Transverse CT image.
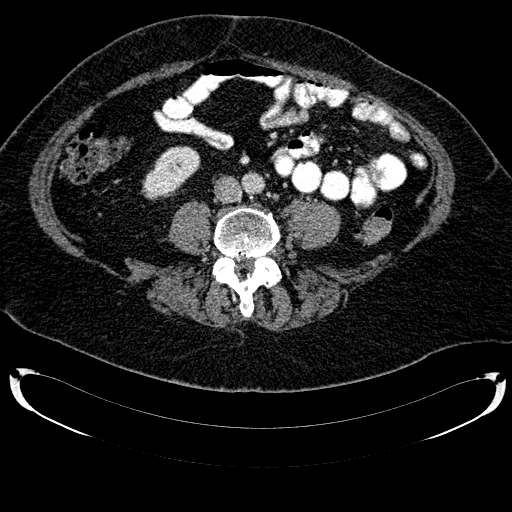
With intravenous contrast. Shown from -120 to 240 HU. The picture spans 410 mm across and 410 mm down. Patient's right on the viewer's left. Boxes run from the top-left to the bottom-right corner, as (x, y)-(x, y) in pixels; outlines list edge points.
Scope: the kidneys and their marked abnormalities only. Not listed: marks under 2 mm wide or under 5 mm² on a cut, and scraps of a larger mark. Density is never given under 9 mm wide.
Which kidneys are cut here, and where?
Right kidney tissue: outline (170, 148) (188, 148) (193, 150) (199, 155) (199, 167) (176, 190) (165, 196) (151, 197) (145, 192) (144, 179) (154, 169) (155, 161) (160, 156) (164, 155) (166, 151). No left kidney on this image.
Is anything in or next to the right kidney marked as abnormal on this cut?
No. No abnormality is recorded in the right kidney on this cut.
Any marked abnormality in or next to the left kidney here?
No.